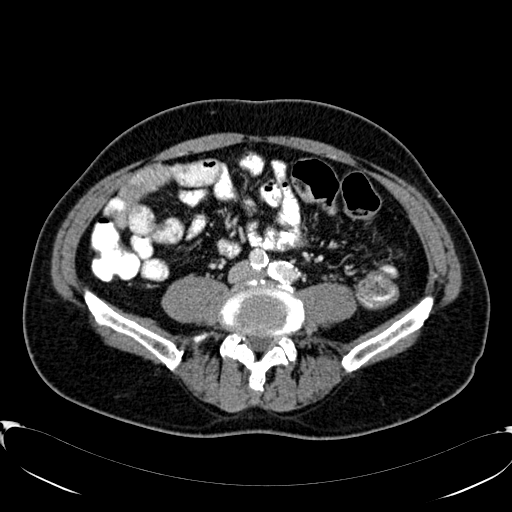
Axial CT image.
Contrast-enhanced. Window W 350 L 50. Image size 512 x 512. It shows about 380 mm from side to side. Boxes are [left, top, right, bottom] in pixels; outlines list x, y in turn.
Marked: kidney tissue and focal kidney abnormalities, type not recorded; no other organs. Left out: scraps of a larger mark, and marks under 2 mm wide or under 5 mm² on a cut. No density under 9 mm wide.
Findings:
This slice is roughly 4 cm below the level of the kidney and shows no kidney.